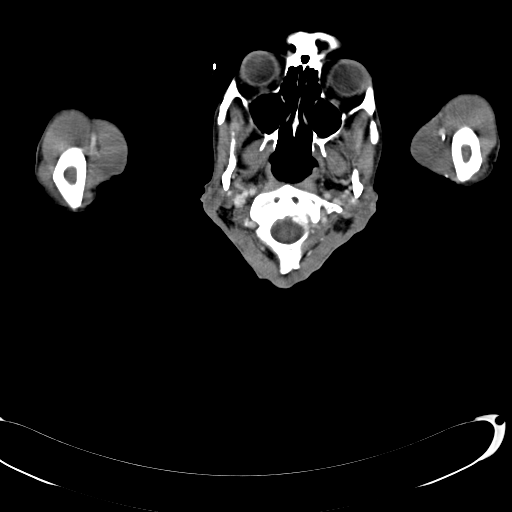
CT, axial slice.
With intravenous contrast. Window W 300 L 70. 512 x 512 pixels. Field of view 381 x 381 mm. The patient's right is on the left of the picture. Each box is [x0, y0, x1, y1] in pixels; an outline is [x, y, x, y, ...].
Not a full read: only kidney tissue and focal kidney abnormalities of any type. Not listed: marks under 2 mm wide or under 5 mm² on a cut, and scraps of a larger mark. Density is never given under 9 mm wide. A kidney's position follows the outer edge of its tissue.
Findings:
The slice lies above the level of the kidney, by about 43 cm; no kidney tissue is cut.